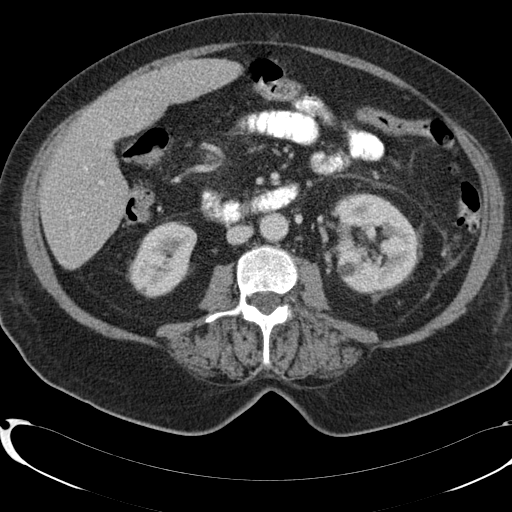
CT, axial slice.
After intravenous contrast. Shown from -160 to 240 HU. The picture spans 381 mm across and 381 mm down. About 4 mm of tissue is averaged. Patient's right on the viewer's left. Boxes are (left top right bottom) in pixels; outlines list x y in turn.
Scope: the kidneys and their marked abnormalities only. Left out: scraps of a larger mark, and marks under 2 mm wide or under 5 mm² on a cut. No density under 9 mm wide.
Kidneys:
The right renal parenchyma is at (128 221 199 299), cut through its lower pole. Left kidney tissue: outline (361 194 378 196 379 198 386 200 387 202 392 204 397 210 399 210 405 218 409 220 409 222 414 228 415 238 417 239 417 265 415 266 414 270 411 272 409 277 401 282 399 285 395 286 394 288 377 290 376 292 372 293 357 292 343 280 344 277 351 276 354 273 355 268 350 263 346 263 339 266 339 251 345 250 337 249 337 246 339 245 340 238 340 220 336 212 336 206 341 200 347 198 348 196).
Focal abnormality of the right kidney, at (141 287 147 294); smaller than 5 mm in this plane. 14 by 10 mm focal abnormality of the left kidney, posteromedial part, at (336 262 356 279); mean about 10 HU, near water density.
Impression: two marked focal abnormalities on this image.